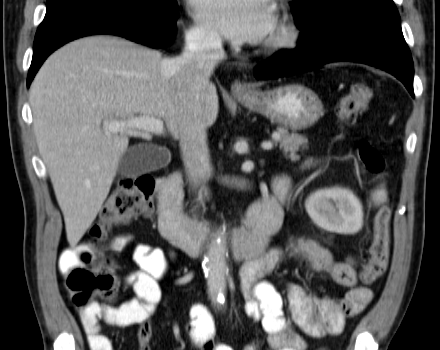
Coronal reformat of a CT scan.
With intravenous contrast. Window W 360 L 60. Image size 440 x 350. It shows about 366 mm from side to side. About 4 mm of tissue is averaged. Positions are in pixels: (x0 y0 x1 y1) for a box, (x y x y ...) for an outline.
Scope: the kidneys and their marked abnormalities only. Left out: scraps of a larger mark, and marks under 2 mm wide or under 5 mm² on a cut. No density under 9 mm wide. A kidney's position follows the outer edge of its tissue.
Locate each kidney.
No right kidney on this image. Left kidney tissue: outline (336 187 344 187 350 190 358 198 363 208 363 218 358 231 348 234 325 231 312 221 306 210 307 198 309 196 319 190).
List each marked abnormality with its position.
No focal abnormality is recorded in the left kidney on this cut.